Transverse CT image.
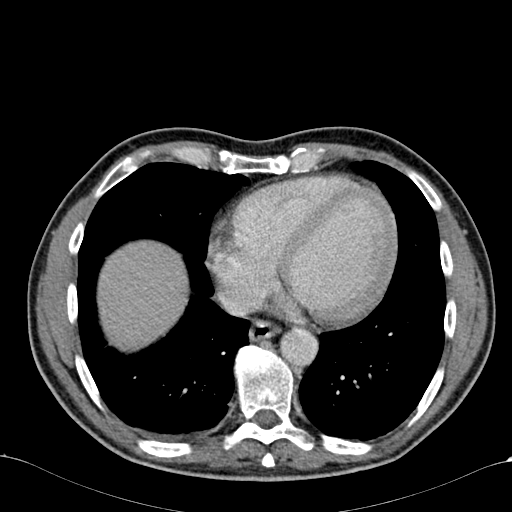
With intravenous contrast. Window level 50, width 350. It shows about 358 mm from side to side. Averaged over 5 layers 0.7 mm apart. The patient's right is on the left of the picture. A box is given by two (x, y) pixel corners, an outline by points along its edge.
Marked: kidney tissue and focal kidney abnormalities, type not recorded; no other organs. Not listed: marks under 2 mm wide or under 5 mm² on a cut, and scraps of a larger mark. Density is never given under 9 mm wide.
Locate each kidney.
This slice is roughly 8 cm above the level of the kidney and shows no kidney.
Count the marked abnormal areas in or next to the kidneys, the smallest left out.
None.